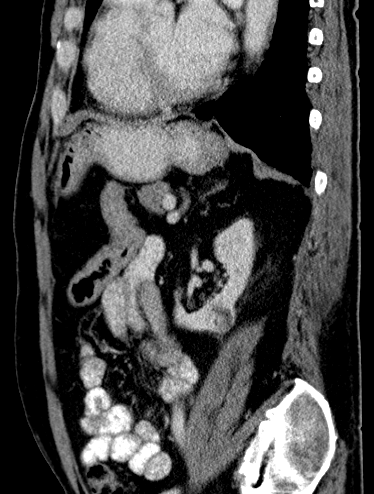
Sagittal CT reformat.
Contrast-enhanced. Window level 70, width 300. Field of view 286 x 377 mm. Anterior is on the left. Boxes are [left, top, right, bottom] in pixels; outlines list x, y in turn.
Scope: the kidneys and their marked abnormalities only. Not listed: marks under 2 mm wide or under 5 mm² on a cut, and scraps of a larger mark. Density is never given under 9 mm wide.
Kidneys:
Left kidney tissue: outline [245, 217, 252, 221, 254, 227, 254, 260, 252, 263, 250, 275, 242, 291, 241, 299, 238, 300, 234, 308, 219, 302, 212, 303, 202, 315, 202, 317, 206, 320, 204, 326, 208, 329, 208, 332, 191, 329, 179, 323, 175, 316, 177, 302, 188, 314, 191, 314, 199, 310, 209, 299, 222, 290, 227, 281, 228, 277, 224, 267, 217, 259, 215, 240, 223, 230, 238, 219].
Abnormality of the left kidney, posterior part, 27 by 24 mm, outline [213, 302, 225, 303, 236, 310, 237, 317, 234, 325, 227, 333, 213, 334, 204, 327, 206, 321, 201, 317, 208, 306]; average density 75 HU, lower than the kidney tissue beside it (about 130 HU).